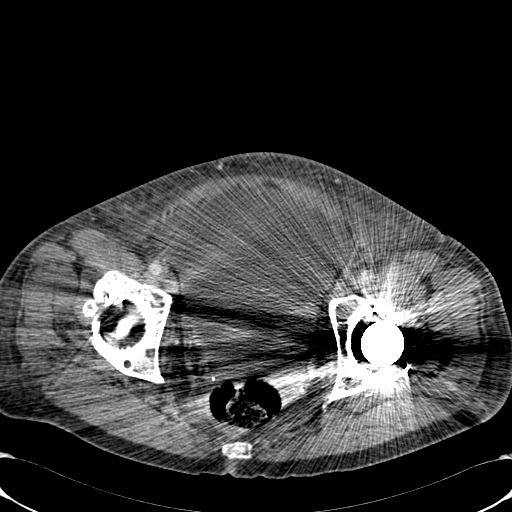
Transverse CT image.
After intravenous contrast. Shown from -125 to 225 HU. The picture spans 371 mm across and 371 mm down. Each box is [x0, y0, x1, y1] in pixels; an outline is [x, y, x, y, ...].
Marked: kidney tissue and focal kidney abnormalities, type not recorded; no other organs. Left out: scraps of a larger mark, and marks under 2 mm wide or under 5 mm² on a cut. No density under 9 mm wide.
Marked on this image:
This slice is about 14 cm below the level of the kidneys and shows no kidney.